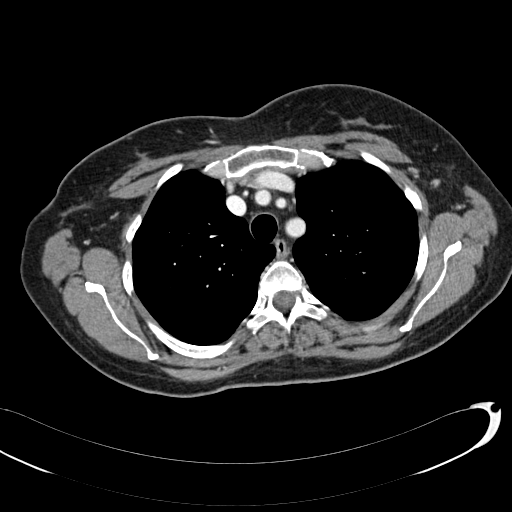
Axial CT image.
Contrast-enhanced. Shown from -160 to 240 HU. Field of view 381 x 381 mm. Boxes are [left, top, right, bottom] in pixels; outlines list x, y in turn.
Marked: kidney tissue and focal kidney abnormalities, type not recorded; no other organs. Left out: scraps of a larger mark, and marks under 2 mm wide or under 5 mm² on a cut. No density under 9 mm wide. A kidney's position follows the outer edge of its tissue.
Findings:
This slice is roughly 22 cm above the level of the kidneys and shows no kidney.